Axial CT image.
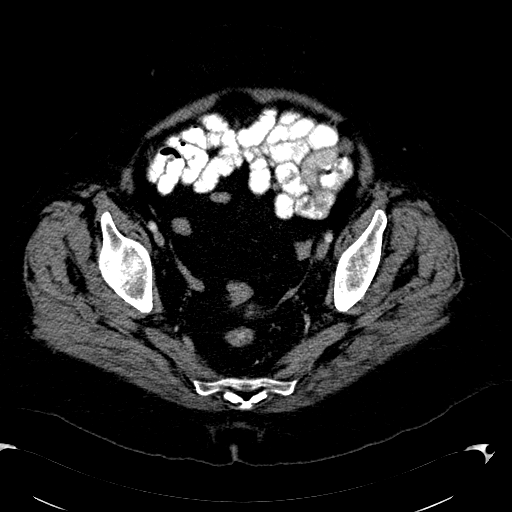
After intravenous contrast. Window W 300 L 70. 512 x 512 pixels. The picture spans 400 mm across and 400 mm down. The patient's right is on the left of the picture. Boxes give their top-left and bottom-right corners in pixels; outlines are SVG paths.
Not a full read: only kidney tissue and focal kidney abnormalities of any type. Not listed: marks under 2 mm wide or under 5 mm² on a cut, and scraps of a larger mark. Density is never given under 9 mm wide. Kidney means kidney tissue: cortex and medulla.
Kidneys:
The slice lies below the level of the kidneys, by about 13 cm; no kidney tissue is cut.